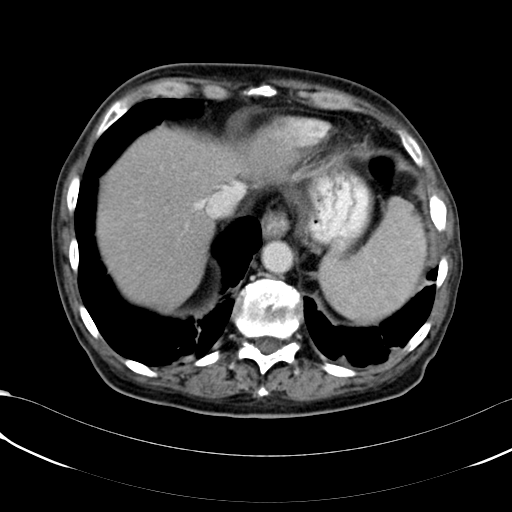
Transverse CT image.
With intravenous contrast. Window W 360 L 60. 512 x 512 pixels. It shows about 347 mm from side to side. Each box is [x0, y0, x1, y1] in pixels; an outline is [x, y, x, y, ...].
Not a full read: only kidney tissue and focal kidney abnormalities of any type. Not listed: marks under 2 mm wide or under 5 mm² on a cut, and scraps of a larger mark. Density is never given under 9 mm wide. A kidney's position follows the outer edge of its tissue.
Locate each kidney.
This slice is about 3 cm above the level of the kidneys and shows no kidney.
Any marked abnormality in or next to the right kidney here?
No.
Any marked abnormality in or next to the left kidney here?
No.